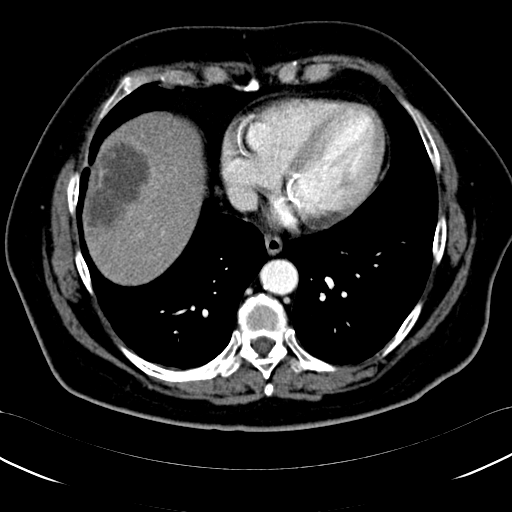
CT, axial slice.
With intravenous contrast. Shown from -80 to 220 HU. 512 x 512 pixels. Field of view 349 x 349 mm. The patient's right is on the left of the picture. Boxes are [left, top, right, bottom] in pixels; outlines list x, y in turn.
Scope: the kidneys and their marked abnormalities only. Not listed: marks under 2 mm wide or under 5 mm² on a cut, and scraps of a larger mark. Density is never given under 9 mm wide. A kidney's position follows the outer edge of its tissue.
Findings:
The slice lies above the level of the kidneys, by about 6 cm; no kidney tissue is cut.